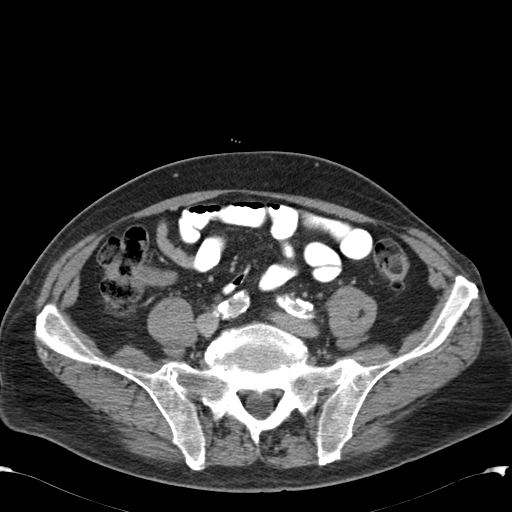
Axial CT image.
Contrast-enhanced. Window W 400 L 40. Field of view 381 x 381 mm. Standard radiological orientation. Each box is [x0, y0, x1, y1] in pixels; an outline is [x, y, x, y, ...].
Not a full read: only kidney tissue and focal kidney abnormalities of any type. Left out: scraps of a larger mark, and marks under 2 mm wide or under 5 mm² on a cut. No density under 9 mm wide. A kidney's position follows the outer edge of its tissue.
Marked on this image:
The slice lies below the level of the kidneys, by about 7 cm; no kidney tissue is cut.